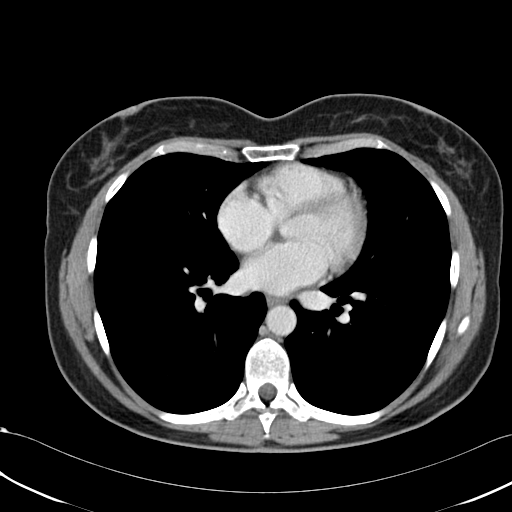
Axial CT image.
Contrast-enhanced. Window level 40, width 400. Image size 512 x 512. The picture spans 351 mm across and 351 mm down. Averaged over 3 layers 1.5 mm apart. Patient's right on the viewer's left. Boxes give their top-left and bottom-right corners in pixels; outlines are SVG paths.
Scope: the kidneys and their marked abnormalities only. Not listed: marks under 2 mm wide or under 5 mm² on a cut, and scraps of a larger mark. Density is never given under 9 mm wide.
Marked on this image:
This slice is about 9 cm above the level of the kidneys and shows no kidney.